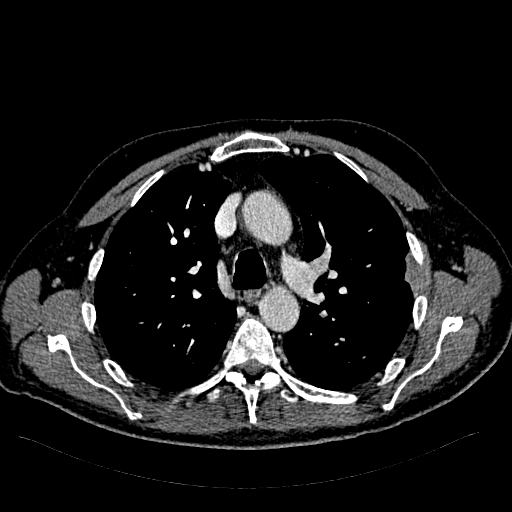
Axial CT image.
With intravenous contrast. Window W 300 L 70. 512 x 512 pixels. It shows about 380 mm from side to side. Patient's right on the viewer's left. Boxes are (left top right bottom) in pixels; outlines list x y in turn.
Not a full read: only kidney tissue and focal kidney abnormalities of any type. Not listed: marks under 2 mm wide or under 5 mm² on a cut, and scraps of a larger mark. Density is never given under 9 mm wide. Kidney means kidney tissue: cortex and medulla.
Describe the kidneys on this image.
No kidney is on this slice, which lies roughly 19 cm above the level of the kidneys.